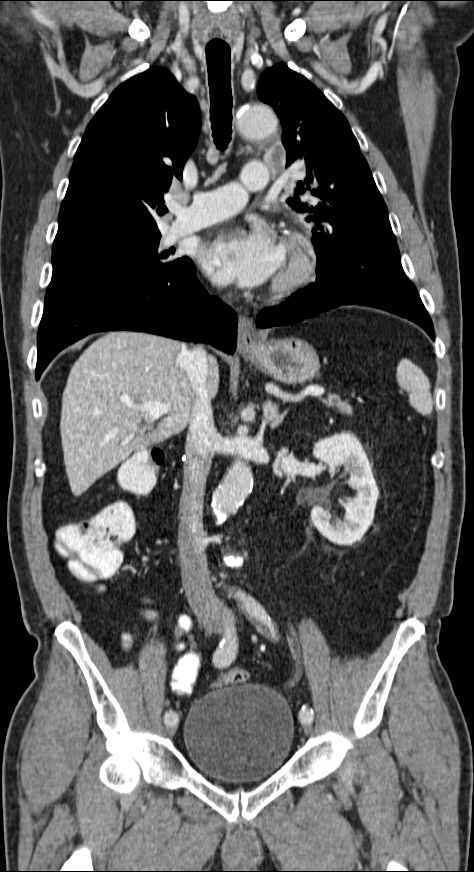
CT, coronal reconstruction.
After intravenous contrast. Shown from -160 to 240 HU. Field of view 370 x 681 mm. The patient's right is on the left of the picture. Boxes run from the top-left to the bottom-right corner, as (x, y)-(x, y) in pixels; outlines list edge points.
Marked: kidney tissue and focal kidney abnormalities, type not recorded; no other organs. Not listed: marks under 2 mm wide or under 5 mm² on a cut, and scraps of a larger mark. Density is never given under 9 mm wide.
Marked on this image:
There is no right kidney. Left kidney tissue: (309, 430)-(381, 547).